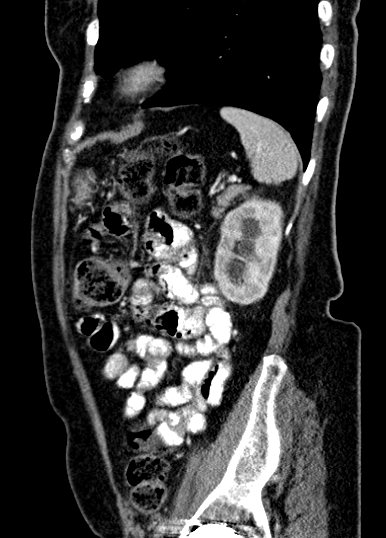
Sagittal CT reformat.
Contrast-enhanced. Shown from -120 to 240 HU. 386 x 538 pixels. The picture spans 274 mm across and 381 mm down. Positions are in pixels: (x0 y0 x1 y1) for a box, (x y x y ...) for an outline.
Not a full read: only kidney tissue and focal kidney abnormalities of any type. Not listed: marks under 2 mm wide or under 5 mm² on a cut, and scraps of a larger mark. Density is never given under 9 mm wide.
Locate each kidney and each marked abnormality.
The left renal parenchyma is at (212 195 284 308).
No abnormality is recorded in the left kidney on this cut.